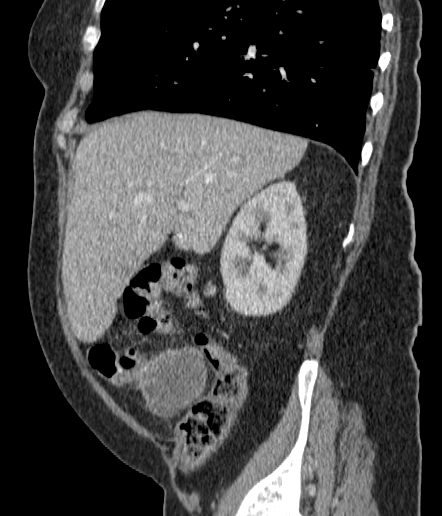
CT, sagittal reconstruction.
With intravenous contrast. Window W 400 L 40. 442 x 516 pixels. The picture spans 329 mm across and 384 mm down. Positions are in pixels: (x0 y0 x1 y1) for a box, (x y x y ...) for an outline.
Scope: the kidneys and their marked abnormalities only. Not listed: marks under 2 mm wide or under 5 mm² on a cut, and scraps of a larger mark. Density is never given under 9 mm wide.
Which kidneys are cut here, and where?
Right kidney tissue: outline (282 181 286 181 294 185 296 192 302 200 304 224 306 226 307 234 307 248 305 253 305 260 302 265 302 270 299 273 298 280 296 282 296 288 291 295 290 300 286 303 283 308 264 316 243 314 237 312 229 304 229 301 226 298 225 283 222 278 221 272 221 256 222 250 224 248 225 238 229 233 229 230 232 227 233 222 240 213 240 210 243 208 243 206 263 190).
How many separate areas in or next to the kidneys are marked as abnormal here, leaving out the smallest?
None.
No focal lesion is recorded in the right kidney on this cut.